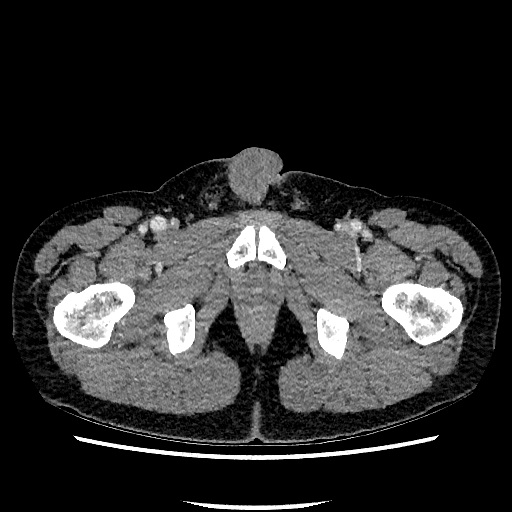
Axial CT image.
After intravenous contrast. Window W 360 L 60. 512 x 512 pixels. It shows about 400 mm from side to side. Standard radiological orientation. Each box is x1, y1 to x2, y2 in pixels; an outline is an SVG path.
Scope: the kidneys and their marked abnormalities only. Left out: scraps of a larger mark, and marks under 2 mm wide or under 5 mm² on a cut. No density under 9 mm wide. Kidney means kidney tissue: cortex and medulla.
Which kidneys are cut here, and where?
This slice is about 23 cm below the level of the kidneys and shows no kidney.
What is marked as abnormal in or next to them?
None.